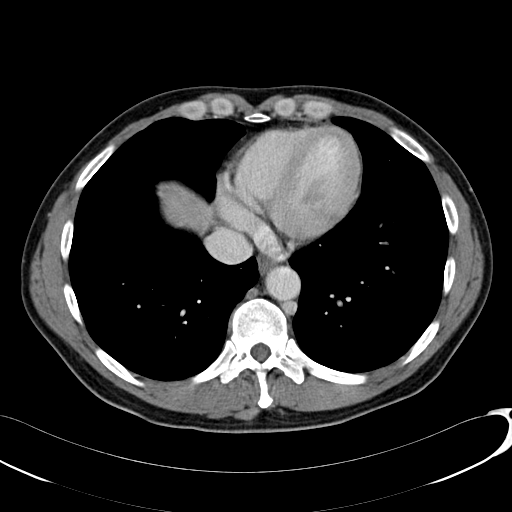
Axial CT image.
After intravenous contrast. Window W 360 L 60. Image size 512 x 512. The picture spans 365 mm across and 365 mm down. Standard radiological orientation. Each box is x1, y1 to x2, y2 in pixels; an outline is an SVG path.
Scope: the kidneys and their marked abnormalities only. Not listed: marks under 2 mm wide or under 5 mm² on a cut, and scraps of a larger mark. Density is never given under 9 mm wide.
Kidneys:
No kidney is on this slice, which lies roughly 7 cm above the level of the kidneys.